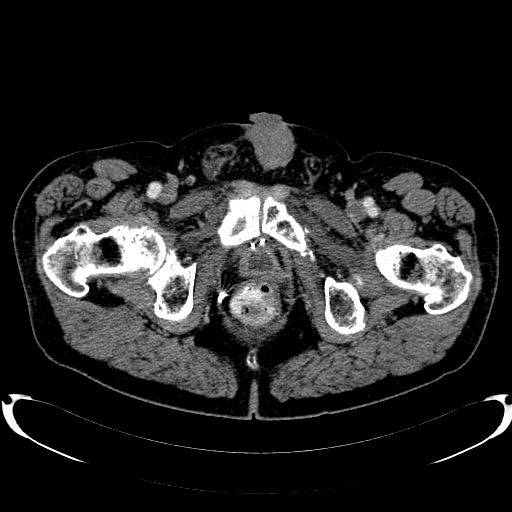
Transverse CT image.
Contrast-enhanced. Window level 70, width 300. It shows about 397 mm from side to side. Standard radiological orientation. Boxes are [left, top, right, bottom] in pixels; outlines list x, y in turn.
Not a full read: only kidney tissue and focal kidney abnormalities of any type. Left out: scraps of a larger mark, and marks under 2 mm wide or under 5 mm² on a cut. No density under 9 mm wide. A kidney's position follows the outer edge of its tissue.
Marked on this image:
This slice is about 19 cm below the level of the kidneys and shows no kidney.